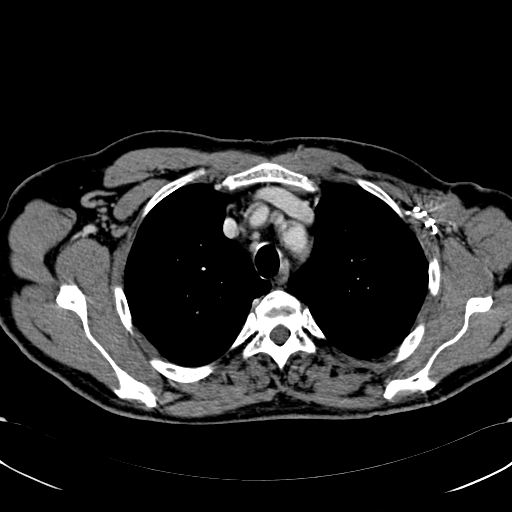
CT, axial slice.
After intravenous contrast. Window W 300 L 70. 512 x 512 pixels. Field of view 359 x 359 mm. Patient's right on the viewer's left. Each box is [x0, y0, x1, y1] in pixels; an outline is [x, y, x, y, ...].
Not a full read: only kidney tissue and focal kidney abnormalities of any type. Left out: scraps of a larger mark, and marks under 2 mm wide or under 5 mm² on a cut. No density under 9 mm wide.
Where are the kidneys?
This slice is about 23 cm above the level of the kidneys and shows no kidney.
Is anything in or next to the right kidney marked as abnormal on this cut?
No.
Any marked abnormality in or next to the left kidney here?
No.